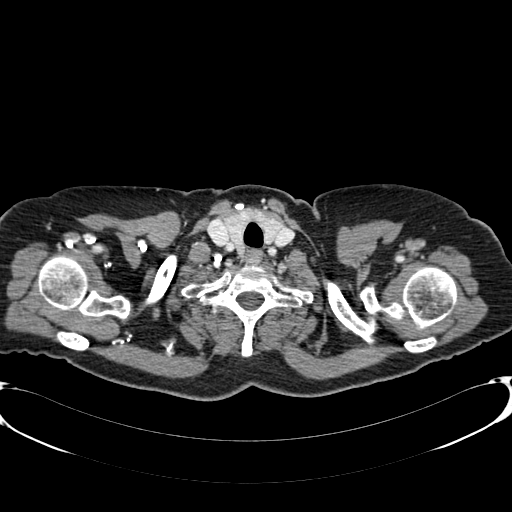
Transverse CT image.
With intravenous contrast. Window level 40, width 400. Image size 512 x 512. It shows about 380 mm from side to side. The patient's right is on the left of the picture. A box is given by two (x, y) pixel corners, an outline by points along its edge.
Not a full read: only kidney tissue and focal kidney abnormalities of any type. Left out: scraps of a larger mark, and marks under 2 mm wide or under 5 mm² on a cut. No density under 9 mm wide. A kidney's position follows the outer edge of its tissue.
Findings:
No kidney is on this slice, which lies roughly 27 cm above the level of the kidney.